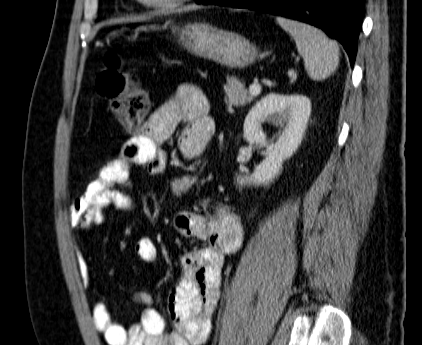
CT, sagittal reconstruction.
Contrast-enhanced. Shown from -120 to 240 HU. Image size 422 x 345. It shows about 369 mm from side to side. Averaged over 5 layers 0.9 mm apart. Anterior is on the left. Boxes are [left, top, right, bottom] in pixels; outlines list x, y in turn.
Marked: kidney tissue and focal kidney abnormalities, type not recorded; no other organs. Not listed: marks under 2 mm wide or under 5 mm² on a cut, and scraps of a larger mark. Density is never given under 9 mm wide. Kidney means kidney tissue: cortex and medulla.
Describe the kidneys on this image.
Left kidney tissue: [237, 92, 313, 185].
No focal abnormality is marked in the left kidney on this image.